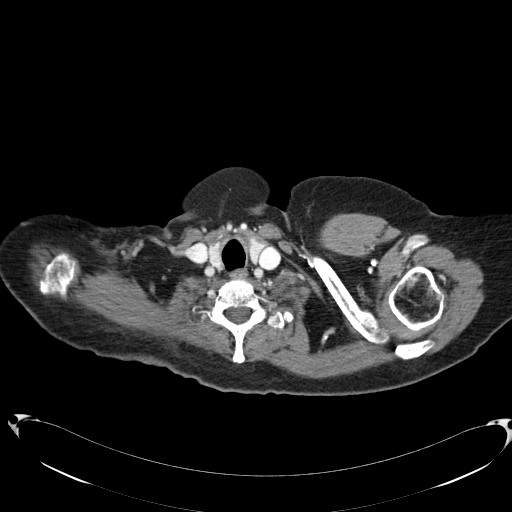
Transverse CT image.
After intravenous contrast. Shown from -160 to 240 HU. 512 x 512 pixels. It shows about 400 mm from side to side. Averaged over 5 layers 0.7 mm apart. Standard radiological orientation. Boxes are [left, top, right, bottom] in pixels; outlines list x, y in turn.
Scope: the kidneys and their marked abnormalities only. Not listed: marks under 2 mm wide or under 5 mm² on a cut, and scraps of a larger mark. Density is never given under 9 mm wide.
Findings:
No kidney is on this slice, which lies about 27 cm above the level of the kidneys.